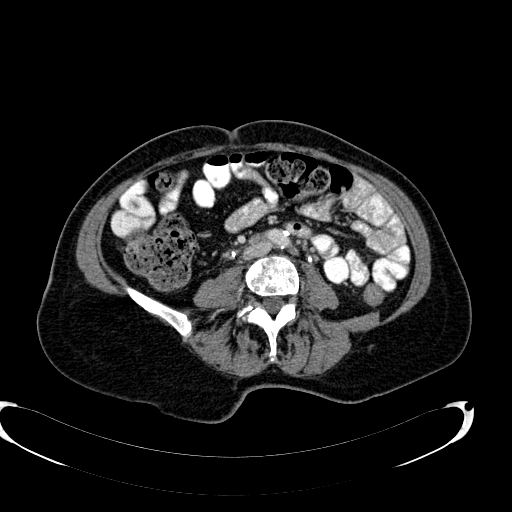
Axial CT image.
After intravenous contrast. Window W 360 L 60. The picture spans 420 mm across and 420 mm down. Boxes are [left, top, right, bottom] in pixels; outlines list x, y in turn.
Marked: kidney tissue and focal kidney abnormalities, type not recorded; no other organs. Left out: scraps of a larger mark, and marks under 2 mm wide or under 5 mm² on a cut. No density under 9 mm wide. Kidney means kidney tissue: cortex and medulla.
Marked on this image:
The slice lies below the level of the kidneys, by about 3 cm; no kidney tissue is cut.